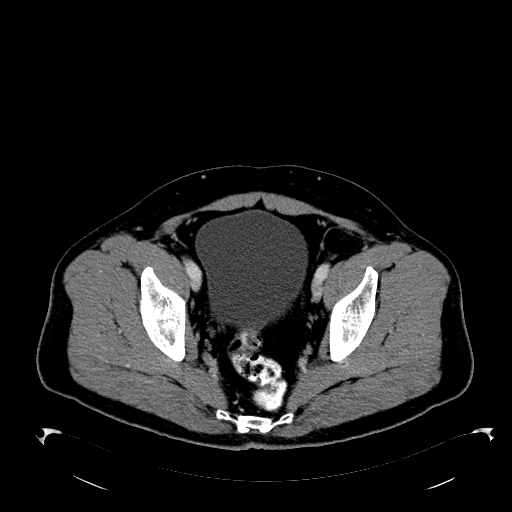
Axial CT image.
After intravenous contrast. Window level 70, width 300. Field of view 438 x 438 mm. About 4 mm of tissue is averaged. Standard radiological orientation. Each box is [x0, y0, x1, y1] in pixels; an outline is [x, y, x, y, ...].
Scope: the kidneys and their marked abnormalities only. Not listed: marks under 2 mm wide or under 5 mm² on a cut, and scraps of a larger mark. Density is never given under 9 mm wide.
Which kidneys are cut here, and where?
This slice is roughly 12 cm below the level of the kidneys and shows no kidney.
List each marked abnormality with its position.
None.